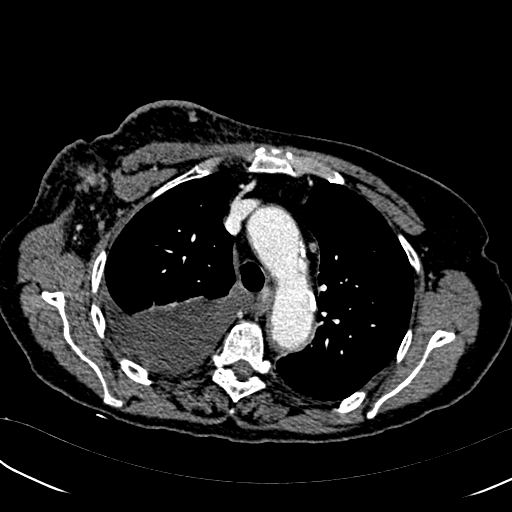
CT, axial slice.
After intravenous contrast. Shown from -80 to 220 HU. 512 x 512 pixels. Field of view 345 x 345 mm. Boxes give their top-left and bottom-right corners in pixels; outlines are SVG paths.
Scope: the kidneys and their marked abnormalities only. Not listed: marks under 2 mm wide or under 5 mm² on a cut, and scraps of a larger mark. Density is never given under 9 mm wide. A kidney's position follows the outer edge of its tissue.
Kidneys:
The slice lies above the level of the kidney, by about 18 cm; no kidney tissue is cut.